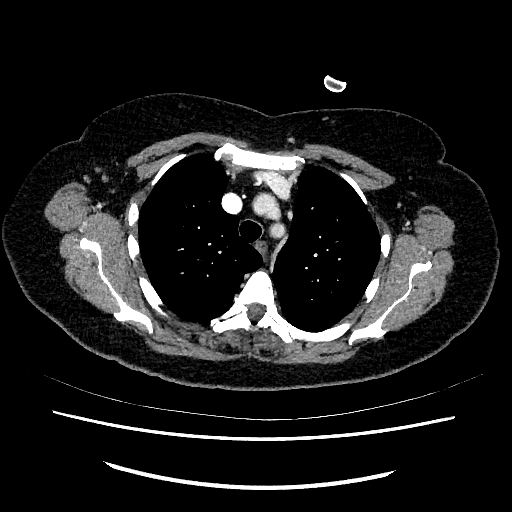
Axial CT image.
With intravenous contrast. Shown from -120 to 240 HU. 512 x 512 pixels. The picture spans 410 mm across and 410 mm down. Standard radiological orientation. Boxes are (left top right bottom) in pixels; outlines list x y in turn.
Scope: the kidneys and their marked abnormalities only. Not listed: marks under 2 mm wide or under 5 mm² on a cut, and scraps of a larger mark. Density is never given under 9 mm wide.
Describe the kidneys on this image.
No kidney is on this slice, which lies roughly 19 cm above the level of the kidneys.